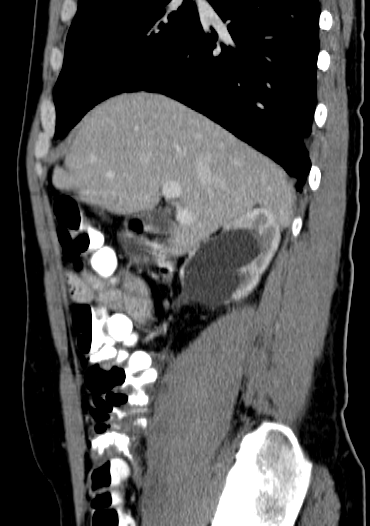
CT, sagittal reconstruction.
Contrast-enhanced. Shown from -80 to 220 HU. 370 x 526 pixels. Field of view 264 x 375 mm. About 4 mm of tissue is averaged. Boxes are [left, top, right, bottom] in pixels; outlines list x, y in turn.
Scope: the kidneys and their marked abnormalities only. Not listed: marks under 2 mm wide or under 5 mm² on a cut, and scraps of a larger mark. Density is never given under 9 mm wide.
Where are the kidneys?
The right renal parenchyma is at [221, 206, 284, 303].
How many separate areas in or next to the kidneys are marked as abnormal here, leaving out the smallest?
None.
No focal abnormality is marked in the right kidney on this image.